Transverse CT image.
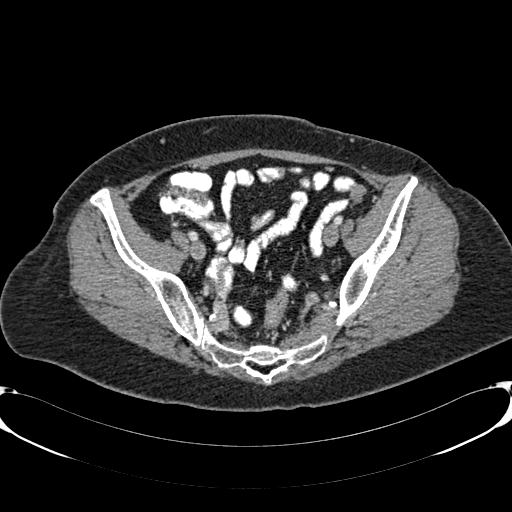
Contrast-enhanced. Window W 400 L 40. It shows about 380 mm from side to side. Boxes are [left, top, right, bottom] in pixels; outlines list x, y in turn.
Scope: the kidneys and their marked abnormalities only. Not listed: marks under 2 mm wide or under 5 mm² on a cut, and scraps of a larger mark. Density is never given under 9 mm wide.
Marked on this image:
This slice is roughly 9 cm below the level of the kidney and shows no kidney.